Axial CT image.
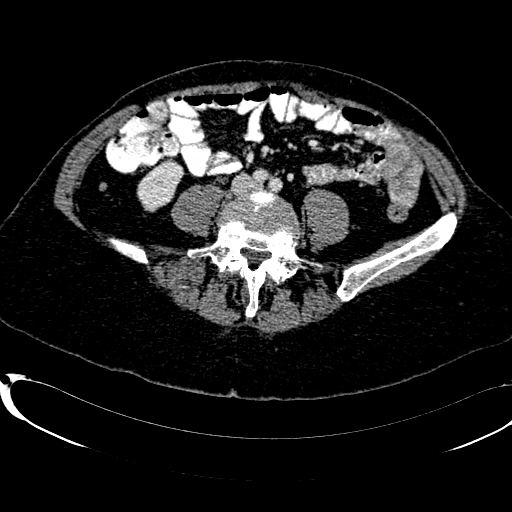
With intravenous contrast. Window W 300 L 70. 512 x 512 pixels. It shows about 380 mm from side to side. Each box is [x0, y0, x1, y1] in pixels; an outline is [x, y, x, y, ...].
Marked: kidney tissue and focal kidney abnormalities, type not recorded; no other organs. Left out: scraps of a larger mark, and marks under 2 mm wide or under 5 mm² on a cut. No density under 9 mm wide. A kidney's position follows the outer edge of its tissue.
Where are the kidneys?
Right kidney [135, 158, 185, 214], cut through its lower third. The left kidney is not seen on this cut.
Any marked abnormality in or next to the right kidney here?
No. The right kidney shows no marked focal abnormality here.
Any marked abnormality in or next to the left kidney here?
No.